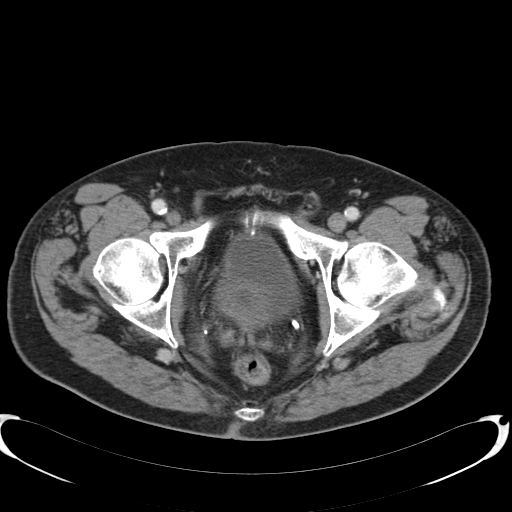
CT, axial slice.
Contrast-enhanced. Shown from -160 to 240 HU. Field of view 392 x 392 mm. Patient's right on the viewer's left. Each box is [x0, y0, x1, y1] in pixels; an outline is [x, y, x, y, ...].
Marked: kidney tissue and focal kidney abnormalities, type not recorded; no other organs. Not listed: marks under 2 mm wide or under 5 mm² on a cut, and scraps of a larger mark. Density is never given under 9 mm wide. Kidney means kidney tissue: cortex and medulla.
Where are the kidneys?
This slice is roughly 15 cm below the level of the kidneys and shows no kidney.
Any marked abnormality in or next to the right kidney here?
No.
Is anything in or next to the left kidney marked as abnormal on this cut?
No.